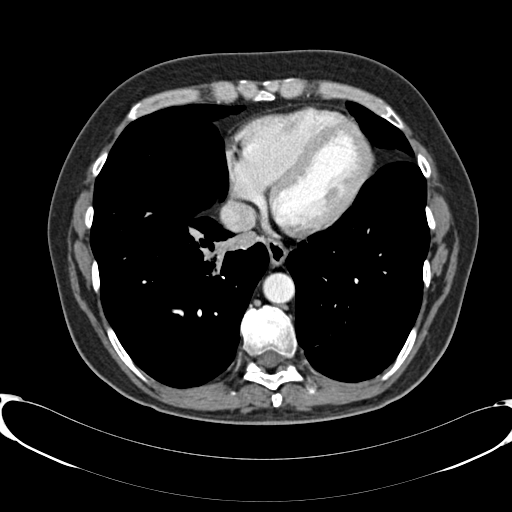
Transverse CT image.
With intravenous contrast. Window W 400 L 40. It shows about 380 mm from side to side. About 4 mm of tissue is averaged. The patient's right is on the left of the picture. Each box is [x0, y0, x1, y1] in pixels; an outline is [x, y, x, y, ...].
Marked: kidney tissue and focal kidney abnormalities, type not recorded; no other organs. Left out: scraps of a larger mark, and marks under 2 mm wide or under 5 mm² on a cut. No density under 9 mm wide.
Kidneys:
This slice is about 10 cm above the level of the kidneys and shows no kidney.